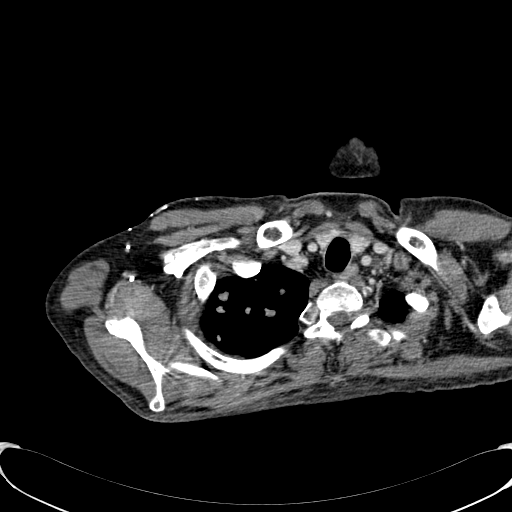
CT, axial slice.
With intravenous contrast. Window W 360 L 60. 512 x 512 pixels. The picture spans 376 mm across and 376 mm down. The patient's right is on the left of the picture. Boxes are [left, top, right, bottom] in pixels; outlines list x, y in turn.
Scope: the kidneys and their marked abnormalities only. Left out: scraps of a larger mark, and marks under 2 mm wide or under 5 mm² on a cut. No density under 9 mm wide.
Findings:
No kidney is on this slice, which lies roughly 24 cm above the level of the kidneys.